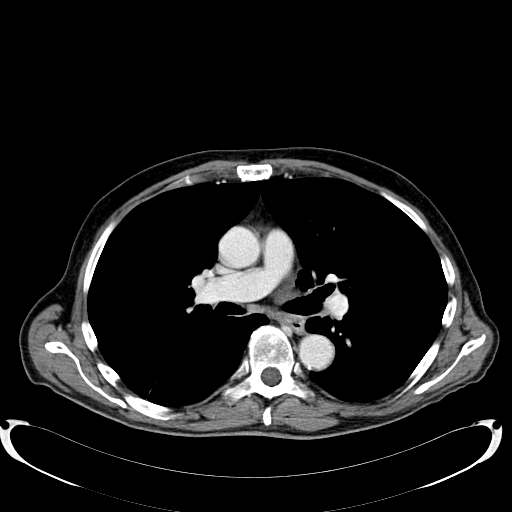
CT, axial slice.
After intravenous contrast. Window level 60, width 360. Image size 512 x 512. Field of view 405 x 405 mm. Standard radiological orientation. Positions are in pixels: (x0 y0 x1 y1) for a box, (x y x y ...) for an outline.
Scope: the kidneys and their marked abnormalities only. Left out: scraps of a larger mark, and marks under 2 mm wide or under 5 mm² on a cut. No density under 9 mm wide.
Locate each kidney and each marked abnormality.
This slice is roughly 17 cm above the level of the kidney and shows no kidney.